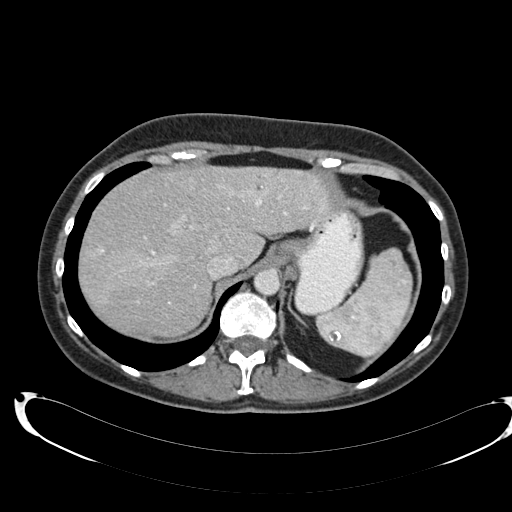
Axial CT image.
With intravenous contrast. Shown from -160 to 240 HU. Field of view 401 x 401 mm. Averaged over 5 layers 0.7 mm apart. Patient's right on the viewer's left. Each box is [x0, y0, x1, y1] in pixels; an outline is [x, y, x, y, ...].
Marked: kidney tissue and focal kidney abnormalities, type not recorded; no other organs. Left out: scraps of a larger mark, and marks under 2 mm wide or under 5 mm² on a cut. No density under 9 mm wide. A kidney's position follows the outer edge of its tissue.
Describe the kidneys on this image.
This slice is less than 3 cm above the level of the kidneys and shows no kidney.